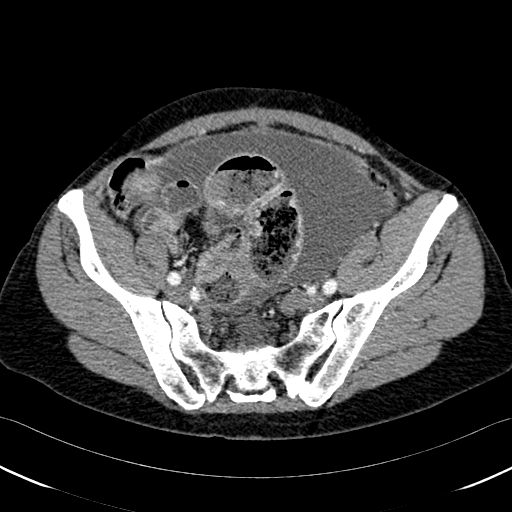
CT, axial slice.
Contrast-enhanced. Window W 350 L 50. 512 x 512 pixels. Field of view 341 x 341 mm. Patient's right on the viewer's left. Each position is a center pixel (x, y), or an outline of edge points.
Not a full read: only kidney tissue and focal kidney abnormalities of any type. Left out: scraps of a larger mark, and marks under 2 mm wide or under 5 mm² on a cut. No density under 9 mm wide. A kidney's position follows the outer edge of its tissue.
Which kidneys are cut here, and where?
This slice is roughly 11 cm below the level of the kidneys and shows no kidney.
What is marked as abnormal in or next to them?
None.